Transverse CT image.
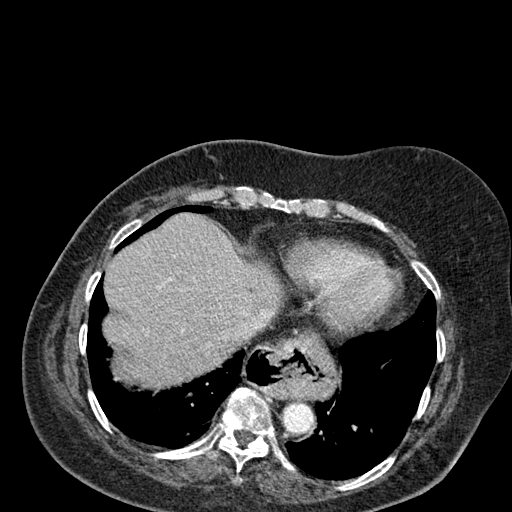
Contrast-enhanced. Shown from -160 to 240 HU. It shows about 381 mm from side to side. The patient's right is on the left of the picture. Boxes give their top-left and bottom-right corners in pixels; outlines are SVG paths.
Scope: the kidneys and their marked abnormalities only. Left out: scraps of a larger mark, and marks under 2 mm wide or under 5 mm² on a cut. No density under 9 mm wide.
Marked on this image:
No kidney is on this slice, which lies about 4 cm above the level of the kidneys.